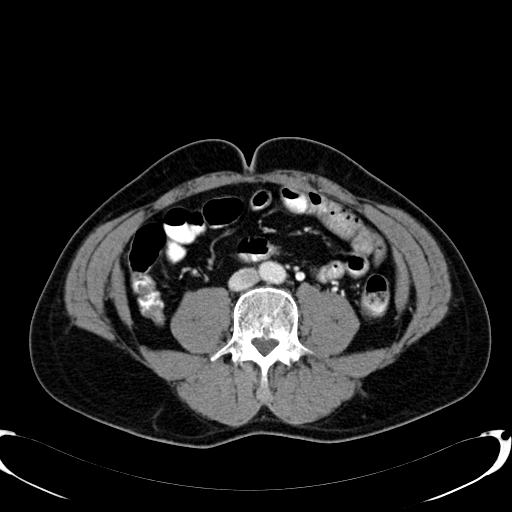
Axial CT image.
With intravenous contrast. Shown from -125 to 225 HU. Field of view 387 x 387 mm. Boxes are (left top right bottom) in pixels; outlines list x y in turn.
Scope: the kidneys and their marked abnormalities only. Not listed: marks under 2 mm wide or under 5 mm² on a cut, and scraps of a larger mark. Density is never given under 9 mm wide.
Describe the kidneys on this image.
The slice lies below the level of the kidney, by about 5 cm; no kidney tissue is cut.